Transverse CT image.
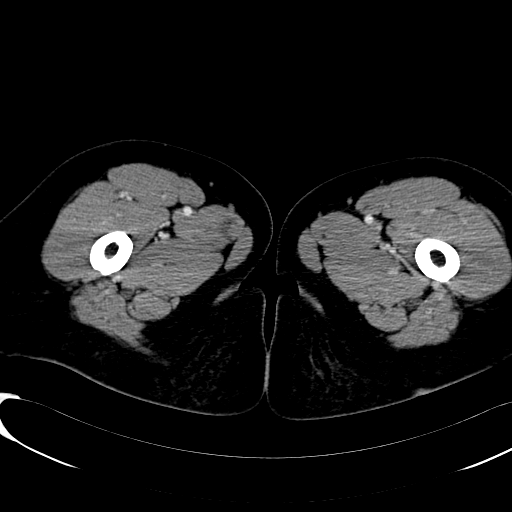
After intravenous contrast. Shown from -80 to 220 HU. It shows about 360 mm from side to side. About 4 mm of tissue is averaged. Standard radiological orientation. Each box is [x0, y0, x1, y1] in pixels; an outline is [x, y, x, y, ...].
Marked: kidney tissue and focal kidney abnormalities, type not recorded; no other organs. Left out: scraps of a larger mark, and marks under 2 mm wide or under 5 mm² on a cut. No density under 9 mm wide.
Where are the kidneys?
The slice lies below the level of the kidneys, by about 27 cm; no kidney tissue is cut.
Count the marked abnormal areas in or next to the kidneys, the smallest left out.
None.